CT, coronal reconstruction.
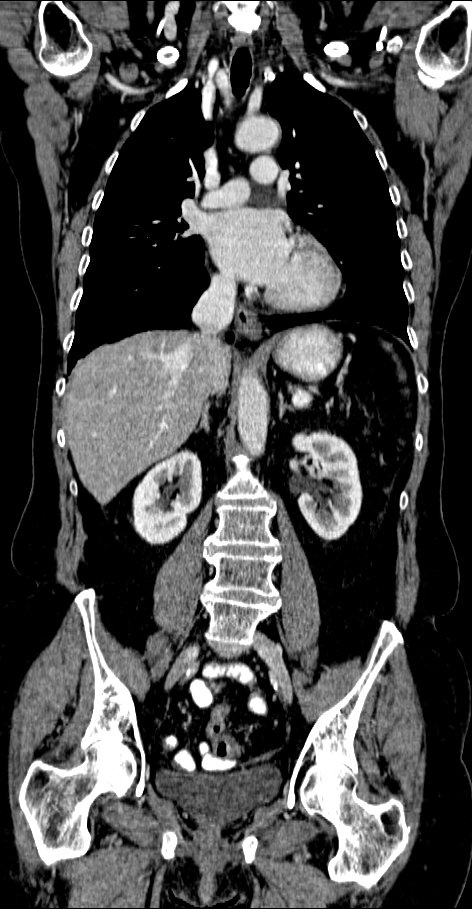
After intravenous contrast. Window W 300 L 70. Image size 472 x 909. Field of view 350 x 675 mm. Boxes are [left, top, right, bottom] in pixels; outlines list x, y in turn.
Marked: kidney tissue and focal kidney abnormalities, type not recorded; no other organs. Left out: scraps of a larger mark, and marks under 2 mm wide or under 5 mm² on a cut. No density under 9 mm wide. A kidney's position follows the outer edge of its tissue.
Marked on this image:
Right kidney tissue: outline [182, 449, 194, 449, 197, 455, 197, 458, 202, 469, 202, 495, 200, 498, 199, 505, 189, 514, 187, 517, 188, 519, 181, 532, 167, 542, 162, 542, 157, 544, 155, 542, 148, 540, 137, 532, 133, 513, 134, 495, 138, 488, 138, 484, 153, 465]. Left kidney tissue: outline [315, 430, 326, 430, 343, 439, 351, 447, 357, 459, 359, 481, 362, 487, 362, 503, 359, 509, 357, 519, 338, 540, 333, 540, 331, 542, 323, 540, 311, 528, 301, 513, 299, 507, 299, 497, 302, 491, 310, 491, 315, 496, 318, 502, 318, 506, 325, 507, 327, 511, 329, 511, 331, 505, 335, 502, 335, 486, 324, 474, 321, 465, 319, 463, 314, 463, 310, 455, 306, 453, 298, 453, 292, 447, 292, 439, 295, 435, 301, 432, 310, 434].
No focal abnormality is marked in either kidney on this image.